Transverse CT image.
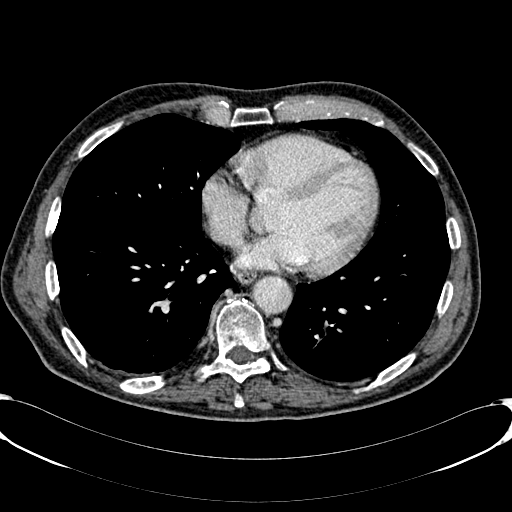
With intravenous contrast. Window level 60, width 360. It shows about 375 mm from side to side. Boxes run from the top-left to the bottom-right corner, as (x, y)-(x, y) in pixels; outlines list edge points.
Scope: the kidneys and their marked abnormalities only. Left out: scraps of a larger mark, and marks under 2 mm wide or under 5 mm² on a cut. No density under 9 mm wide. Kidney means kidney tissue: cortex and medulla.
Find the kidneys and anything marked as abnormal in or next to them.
The slice lies above the level of the kidneys, by roughly 10 cm; no kidney tissue is cut.